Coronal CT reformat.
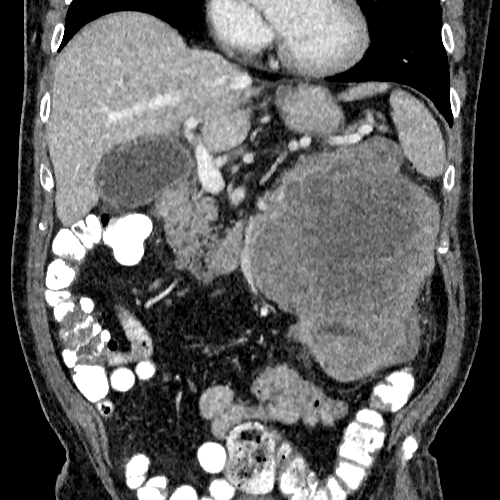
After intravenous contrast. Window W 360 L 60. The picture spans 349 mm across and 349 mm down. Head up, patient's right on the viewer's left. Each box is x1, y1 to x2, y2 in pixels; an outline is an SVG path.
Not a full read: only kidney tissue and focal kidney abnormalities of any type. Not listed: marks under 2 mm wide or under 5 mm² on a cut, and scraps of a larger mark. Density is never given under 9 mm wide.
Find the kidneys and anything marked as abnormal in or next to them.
The right kidney is not seen on this cut. On the left, this cut meets only the focal lesion; it joins the kidney tissue on other slices.
174 x 130 mm focal lesion of the left kidney, outline M376 135L384 136L395 143L402 154L401 166L399 168L401 172L407 175L413 182L417 183L425 191L426 195L433 202L434 209L440 212V220L437 227L438 230L435 233L427 280L419 292V296L415 304V312L419 338V351L417 356L410 362L391 364L383 367L379 371L364 375L358 379L349 382H343L332 376H329L312 358L305 343L299 339V332L297 330H294L299 324L298 318L294 313H288L279 307L275 300L271 296L267 295L266 291L257 281L248 251V245L250 235L255 225L258 214L260 211L264 209L265 205L263 201L260 198L263 197L271 189L277 187L279 183L292 172L297 164L315 154L333 152L336 149L347 144L364 142Z; average density 55 HU.